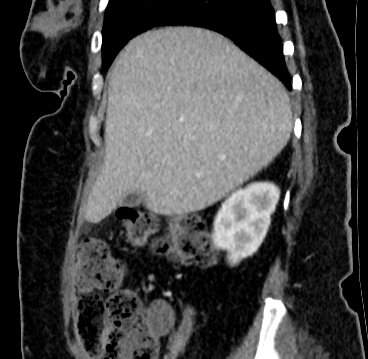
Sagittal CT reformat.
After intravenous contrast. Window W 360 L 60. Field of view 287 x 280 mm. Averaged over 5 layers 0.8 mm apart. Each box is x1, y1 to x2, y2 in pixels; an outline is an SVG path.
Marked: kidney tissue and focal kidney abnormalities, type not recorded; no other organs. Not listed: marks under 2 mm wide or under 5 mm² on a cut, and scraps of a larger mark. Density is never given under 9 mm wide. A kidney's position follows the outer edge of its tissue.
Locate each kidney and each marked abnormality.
Right kidney tissue: outline M263 181L274 183L279 188L280 191L279 202L277 204L275 212L272 215L270 227L257 252L236 264H231L227 259V254L213 245V222L222 202L231 193L254 182Z.
The right kidney shows no marked lesion here.